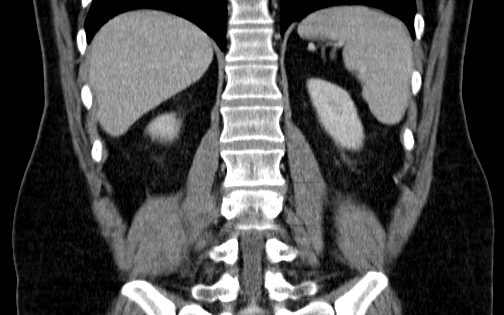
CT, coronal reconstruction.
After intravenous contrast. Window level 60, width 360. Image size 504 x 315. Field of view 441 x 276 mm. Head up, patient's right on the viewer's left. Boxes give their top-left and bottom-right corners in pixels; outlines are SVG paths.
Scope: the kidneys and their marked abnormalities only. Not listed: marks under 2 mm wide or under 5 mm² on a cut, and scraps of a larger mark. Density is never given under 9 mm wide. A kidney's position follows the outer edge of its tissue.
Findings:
Right kidney tissue: x1=147 y1=113 x2=180 y2=142. The left renal parenchyma is at x1=305 y1=76 x2=364 y2=151.
No focal abnormality is marked in either kidney on this image.